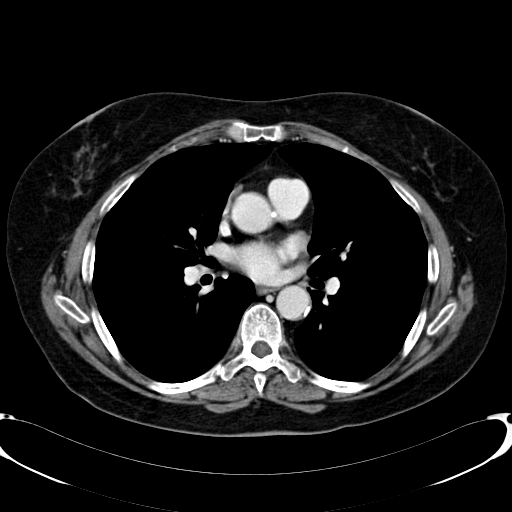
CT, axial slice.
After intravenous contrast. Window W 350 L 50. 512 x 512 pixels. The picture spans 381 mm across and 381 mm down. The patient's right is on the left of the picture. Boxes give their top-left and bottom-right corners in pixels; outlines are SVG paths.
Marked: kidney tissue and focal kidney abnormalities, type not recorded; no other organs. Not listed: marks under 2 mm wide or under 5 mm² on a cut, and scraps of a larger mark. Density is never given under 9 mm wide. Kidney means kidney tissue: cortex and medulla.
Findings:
The slice lies above the level of the kidney, by about 12 cm; no kidney tissue is cut.